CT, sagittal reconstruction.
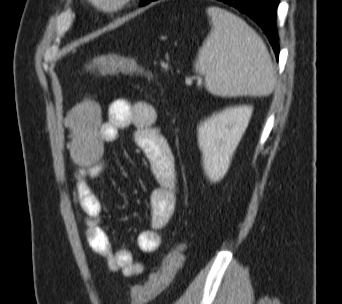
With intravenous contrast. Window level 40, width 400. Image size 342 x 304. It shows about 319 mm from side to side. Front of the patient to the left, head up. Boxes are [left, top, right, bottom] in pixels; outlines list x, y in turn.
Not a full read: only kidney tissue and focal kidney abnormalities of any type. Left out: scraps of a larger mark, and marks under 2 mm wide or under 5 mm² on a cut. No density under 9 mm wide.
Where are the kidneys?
Left kidney [195, 105, 253, 183].
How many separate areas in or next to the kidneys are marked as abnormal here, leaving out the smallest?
None.
The left kidney shows no marked focal abnormality here.